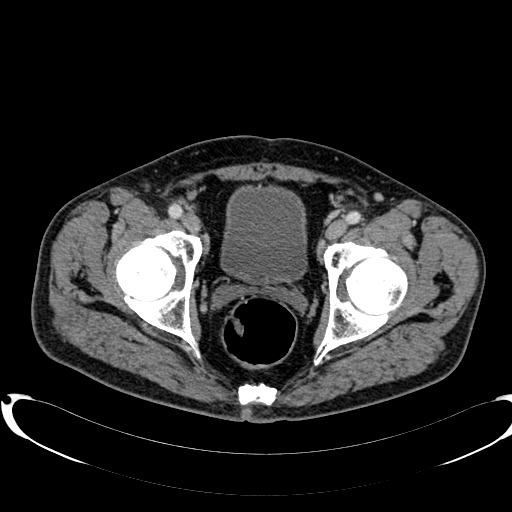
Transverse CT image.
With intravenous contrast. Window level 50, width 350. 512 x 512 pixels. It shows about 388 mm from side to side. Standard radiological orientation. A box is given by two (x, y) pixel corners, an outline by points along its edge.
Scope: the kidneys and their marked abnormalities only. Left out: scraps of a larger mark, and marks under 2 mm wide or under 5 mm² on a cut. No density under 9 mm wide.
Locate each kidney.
No kidney is on this slice, which lies roughly 14 cm below the level of the kidneys.
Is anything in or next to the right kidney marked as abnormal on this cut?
No.
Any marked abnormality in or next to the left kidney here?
No.